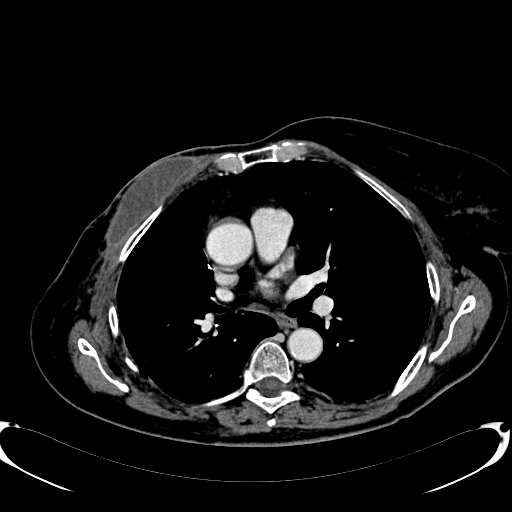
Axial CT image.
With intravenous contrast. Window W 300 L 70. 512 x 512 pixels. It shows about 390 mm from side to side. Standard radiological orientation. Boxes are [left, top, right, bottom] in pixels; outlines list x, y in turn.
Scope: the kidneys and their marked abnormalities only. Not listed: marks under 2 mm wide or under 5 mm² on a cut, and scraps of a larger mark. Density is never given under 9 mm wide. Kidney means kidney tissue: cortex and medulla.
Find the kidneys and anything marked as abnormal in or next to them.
This slice is about 15 cm above the level of the kidney and shows no kidney.